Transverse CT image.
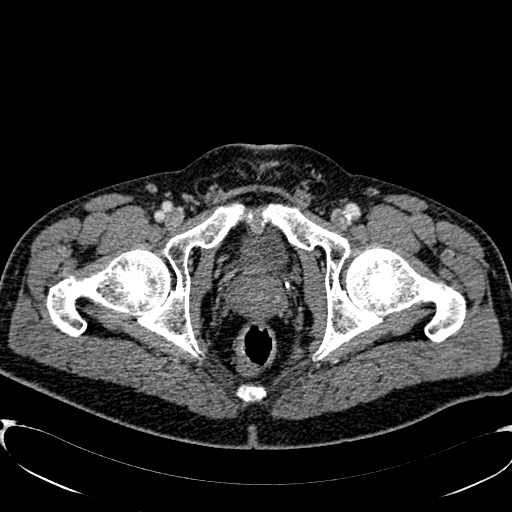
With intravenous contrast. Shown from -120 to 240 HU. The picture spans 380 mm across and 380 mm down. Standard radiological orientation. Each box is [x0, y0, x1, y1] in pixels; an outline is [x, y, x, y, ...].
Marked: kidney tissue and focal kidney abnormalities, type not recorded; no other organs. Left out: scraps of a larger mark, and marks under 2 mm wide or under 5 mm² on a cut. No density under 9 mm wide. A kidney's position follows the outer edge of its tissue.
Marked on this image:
No kidney is on this slice, which lies about 19 cm below the level of the kidney.